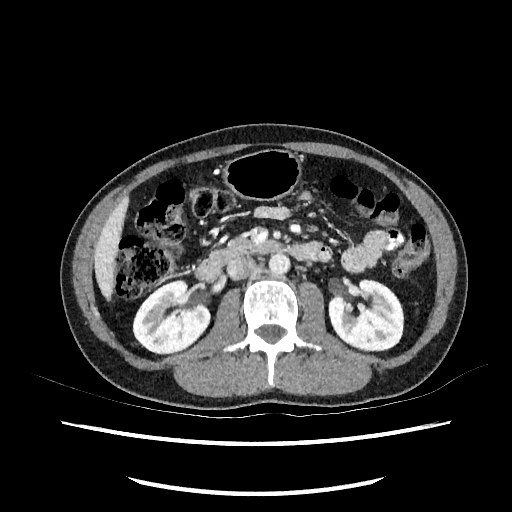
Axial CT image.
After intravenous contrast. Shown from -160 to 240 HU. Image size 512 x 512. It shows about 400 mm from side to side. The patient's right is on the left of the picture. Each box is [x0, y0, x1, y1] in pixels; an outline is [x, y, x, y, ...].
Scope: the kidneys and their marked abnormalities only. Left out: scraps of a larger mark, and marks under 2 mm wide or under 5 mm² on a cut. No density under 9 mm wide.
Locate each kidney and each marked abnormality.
Right kidney [131, 279, 213, 356], cut through its middle third. Left kidney tissue: [327, 278, 406, 353], at the level of its middle third.
No focal abnormality is marked in either kidney on this image.